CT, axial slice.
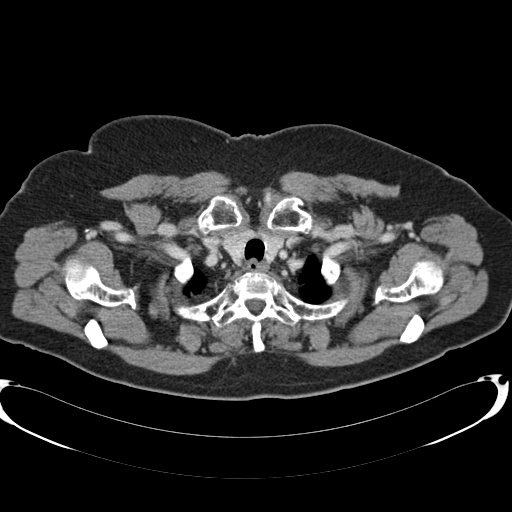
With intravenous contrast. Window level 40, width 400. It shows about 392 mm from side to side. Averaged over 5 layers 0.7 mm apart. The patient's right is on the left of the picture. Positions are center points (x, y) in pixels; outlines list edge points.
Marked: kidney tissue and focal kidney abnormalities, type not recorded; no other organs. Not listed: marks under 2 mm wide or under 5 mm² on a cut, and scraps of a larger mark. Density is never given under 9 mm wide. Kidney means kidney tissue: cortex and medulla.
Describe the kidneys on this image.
This slice is roughly 21 cm above the level of the kidneys and shows no kidney.